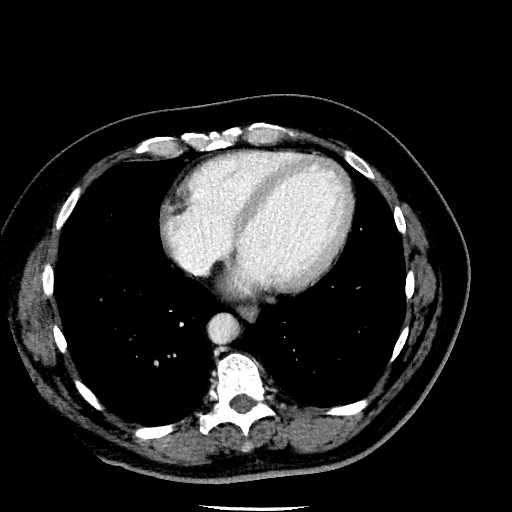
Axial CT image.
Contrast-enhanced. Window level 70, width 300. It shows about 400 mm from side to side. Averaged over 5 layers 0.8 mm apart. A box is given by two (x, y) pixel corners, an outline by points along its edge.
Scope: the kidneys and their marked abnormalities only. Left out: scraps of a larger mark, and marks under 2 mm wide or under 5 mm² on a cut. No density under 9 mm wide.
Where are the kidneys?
The slice lies above the level of the kidney, by roughly 6 cm; no kidney tissue is cut.
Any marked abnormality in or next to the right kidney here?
No.
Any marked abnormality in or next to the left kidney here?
No.